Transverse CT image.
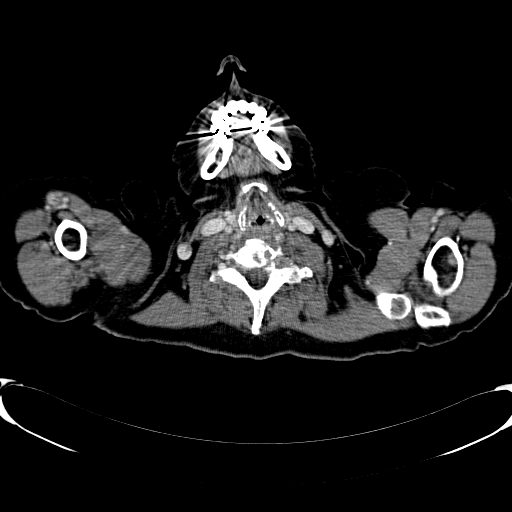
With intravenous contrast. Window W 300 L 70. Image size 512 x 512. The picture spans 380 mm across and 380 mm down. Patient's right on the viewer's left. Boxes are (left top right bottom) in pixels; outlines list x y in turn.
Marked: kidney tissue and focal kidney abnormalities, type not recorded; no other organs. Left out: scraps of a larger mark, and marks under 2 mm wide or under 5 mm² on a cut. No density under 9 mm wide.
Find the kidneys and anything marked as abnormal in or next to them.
No kidney is on this slice, which lies about 21 cm above the level of the kidneys.